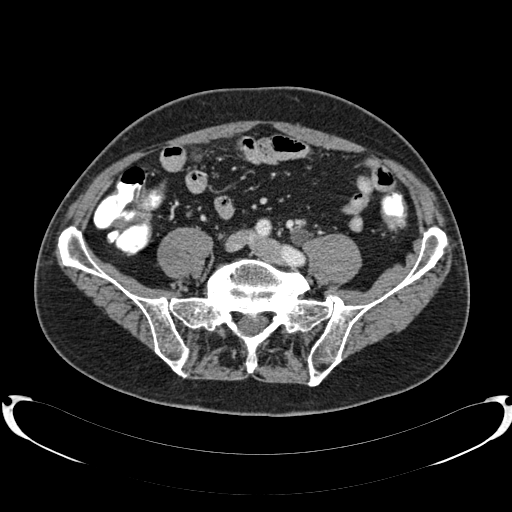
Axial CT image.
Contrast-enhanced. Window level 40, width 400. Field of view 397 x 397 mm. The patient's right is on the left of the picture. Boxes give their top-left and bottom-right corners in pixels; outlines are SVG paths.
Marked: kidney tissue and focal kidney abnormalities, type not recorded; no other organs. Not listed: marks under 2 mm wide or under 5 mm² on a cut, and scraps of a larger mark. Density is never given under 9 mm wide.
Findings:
The slice lies below the level of the kidneys, by roughly 4 cm; no kidney tissue is cut.